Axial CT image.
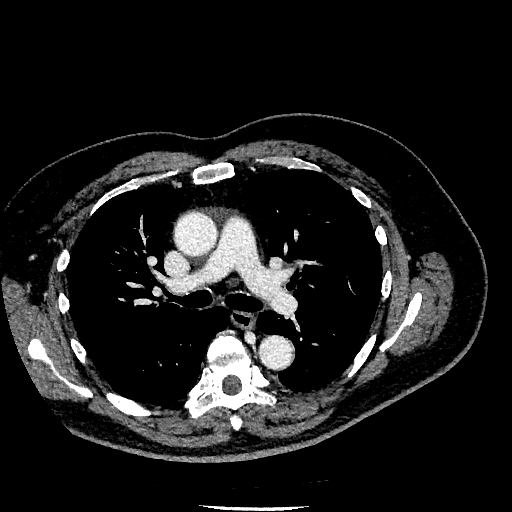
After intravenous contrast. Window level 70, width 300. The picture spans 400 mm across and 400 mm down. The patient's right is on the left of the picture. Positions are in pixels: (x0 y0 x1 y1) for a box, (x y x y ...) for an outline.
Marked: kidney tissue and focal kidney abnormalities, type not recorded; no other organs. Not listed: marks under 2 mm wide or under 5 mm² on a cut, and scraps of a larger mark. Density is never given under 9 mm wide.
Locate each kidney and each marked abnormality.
This slice is roughly 13 cm above the level of the kidney and shows no kidney.